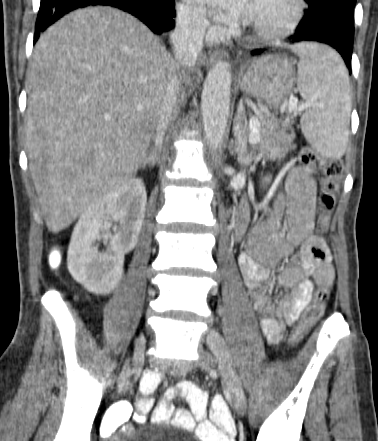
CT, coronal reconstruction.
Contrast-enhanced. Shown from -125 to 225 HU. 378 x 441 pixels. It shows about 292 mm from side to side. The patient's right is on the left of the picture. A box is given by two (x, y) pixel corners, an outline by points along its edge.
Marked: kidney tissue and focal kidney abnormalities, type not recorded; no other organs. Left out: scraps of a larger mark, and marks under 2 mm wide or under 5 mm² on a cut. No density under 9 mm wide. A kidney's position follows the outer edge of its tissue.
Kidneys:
Right kidney tissue: outline (133, 179) (139, 179) (142, 181) (143, 188) (146, 193) (145, 212) (142, 223) (142, 229) (139, 231) (139, 235) (133, 246) (131, 250) (132, 252) (124, 254) (123, 274) (120, 278) (119, 283) (106, 294) (97, 294) (77, 282) (70, 274) (69, 260) (67, 255) (70, 250) (70, 239) (73, 234) (75, 226) (86, 210) (100, 200) (118, 191). No left kidney on this image.
No focal abnormality is marked in the right kidney on this image.